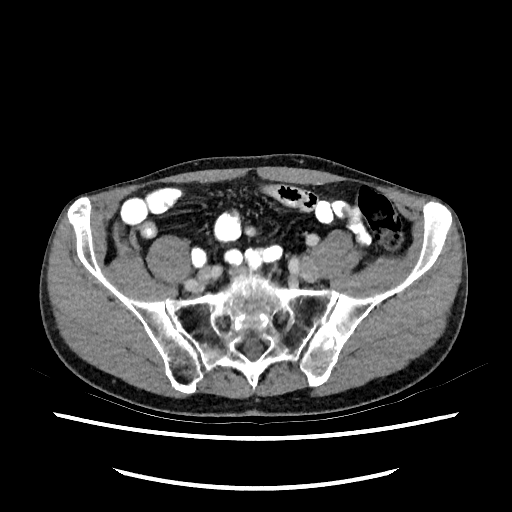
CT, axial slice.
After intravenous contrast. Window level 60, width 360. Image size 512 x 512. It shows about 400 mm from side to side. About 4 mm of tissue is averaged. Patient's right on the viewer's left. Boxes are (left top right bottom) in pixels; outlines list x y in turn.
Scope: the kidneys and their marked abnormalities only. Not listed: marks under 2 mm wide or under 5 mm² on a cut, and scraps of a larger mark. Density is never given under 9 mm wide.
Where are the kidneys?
The slice lies below the level of the kidneys, by roughly 10 cm; no kidney tissue is cut.
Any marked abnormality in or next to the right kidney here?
No.
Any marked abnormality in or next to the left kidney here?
No.